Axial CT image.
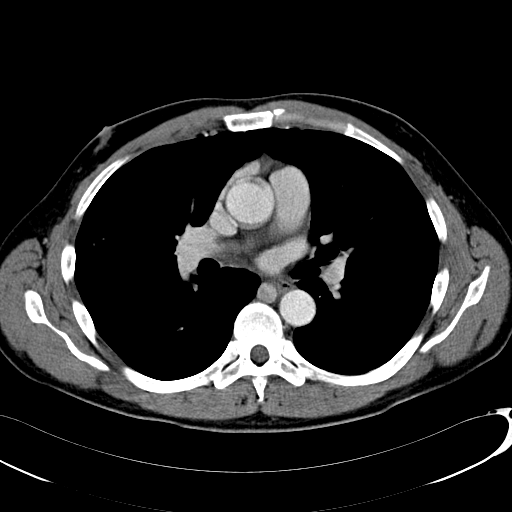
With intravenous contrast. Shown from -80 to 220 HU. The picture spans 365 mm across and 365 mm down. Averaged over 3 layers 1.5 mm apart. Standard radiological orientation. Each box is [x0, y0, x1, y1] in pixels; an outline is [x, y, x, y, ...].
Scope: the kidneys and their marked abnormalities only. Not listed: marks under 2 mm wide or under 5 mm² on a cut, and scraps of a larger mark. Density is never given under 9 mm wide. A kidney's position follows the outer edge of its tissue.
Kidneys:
No kidney is on this slice, which lies about 15 cm above the level of the kidneys.